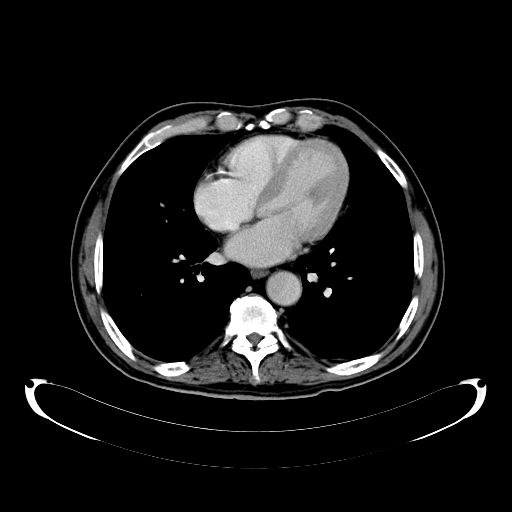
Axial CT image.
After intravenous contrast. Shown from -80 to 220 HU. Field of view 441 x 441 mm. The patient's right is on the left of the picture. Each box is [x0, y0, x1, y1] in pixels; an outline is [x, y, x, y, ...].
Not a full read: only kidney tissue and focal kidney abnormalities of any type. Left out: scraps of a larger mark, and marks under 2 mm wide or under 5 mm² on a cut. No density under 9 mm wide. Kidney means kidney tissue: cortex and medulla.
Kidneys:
No kidney is on this slice, which lies about 9 cm above the level of the kidneys.